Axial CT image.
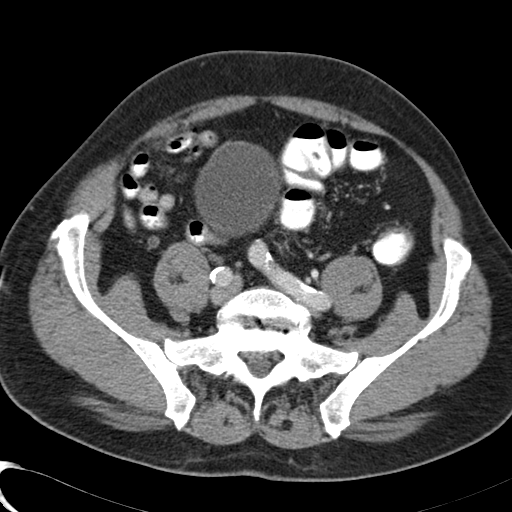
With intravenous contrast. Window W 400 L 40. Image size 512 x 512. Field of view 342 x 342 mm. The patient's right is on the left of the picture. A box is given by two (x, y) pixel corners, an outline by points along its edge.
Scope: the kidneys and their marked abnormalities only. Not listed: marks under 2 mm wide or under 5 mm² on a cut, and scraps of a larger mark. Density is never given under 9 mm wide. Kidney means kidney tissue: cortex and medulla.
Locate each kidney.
No kidney is on this slice, which lies about 5 cm below the level of the kidneys.
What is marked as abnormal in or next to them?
None.